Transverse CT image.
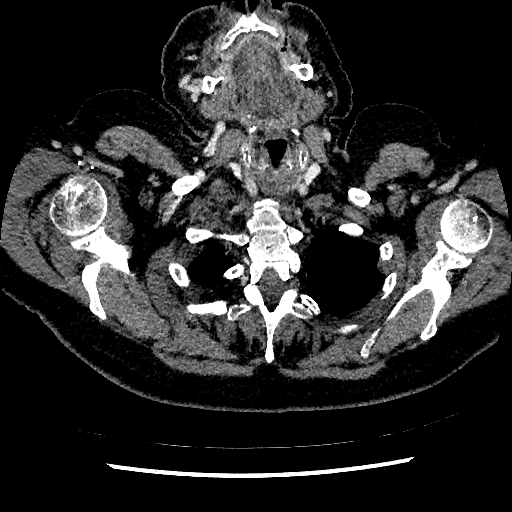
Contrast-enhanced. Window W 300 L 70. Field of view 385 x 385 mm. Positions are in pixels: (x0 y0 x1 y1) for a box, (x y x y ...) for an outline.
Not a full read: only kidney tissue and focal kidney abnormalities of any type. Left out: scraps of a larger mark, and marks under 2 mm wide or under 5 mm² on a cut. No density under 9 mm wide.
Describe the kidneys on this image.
This slice is about 20 cm above the level of the kidneys and shows no kidney.